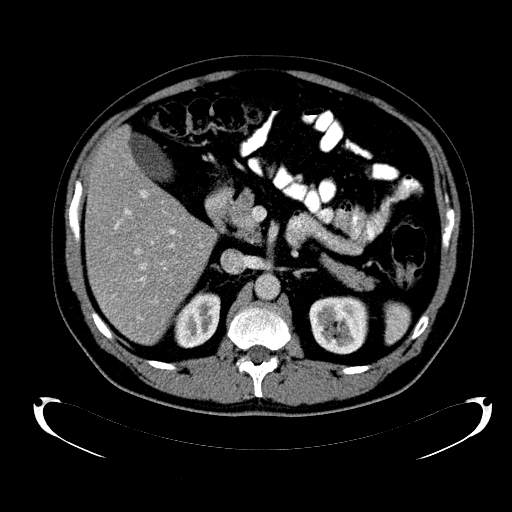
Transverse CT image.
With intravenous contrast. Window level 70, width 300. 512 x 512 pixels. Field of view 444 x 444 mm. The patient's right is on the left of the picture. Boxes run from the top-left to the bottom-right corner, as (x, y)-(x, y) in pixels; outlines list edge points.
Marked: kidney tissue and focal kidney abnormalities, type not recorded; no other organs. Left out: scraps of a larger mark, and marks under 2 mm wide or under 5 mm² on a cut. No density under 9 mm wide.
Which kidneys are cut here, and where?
Right kidney tissue: outline (206, 293) (213, 293) (217, 295) (220, 300) (220, 320) (216, 332) (209, 340) (203, 344) (192, 348) (184, 348) (180, 346) (176, 340) (176, 319) (183, 308) (194, 298); the slice crosses its upper pole. Left kidney tissue: outline (328, 297) (355, 297) (364, 304) (367, 312) (367, 335) (364, 344) (358, 350) (348, 354) (335, 354) (319, 346) (314, 338) (310, 322) (310, 308) (315, 301), at the level of its upper pole.
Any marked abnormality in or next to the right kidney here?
No. The right kidney shows no marked lesion here.
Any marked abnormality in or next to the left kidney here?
No. No lesion is recorded in the left kidney on this cut.